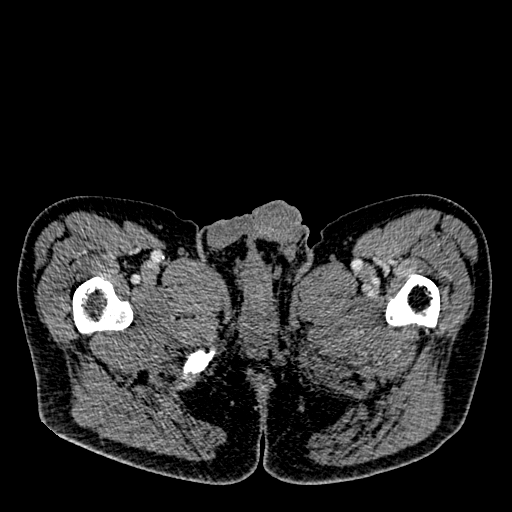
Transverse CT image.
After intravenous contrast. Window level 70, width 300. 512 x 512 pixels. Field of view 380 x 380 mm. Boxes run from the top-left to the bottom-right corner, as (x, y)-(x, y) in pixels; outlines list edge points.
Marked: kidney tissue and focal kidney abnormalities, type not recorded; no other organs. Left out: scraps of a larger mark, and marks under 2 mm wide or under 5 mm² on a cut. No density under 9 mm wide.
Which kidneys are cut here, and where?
This slice is about 23 cm below the level of the kidney and shows no kidney.
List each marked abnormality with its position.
None.